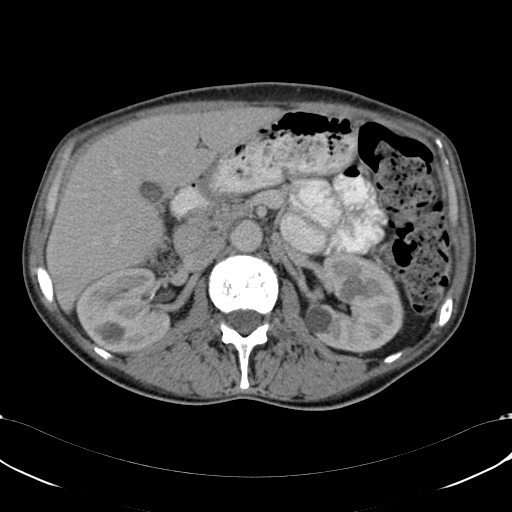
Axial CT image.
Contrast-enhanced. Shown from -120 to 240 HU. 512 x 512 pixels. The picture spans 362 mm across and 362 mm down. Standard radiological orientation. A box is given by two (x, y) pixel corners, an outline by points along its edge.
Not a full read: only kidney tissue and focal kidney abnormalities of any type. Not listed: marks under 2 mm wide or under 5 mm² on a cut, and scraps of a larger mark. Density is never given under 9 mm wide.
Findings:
Right kidney (75, 266)-(172, 354); the slice crosses its middle third. Left kidney tissue: outline (337, 255) (356, 255) (354, 256) (361, 257) (373, 262) (390, 274) (397, 285) (400, 302) (403, 306) (402, 327) (397, 332) (395, 337) (387, 344) (374, 351) (348, 352) (326, 345) (314, 337) (314, 334) (317, 332) (325, 332) (328, 329) (328, 326) (331, 322) (331, 316) (325, 310) (321, 309) (319, 306) (312, 308) (309, 307) (310, 296) (317, 288) (321, 288) (324, 292) (323, 300) (321, 302) (323, 304) (329, 305) (336, 311) (341, 312) (348, 317) (351, 315) (352, 311) (350, 309) (350, 306) (347, 303) (337, 299) (334, 294) (329, 293) (325, 288) (323, 282) (323, 270) (325, 260) (329, 257); the slice crosses its middle third.
| Finding | Site and notes | Size | Density | Location |
|---|---|---|---|---|
| abnormality, right kidney | posterior part | 18 x 13 mm | average density 20 HU, near water density, hypodense to the adjacent parenchyma (105 HU) | (99, 322)-(126, 343) |
| abnormality, left kidney | medial part | 20 x 19 mm | attenuation near 5 HU, close to water in density, darker than the nearby kidney tissue (about 75 HU) | (304, 305)-(332, 335) |
| abnormality, left kidney | anteromedial part | 13 x 11 mm | average density 40 HU, lower than the kidney tissue beside it (about 70 HU) | (343, 280)-(360, 299) |